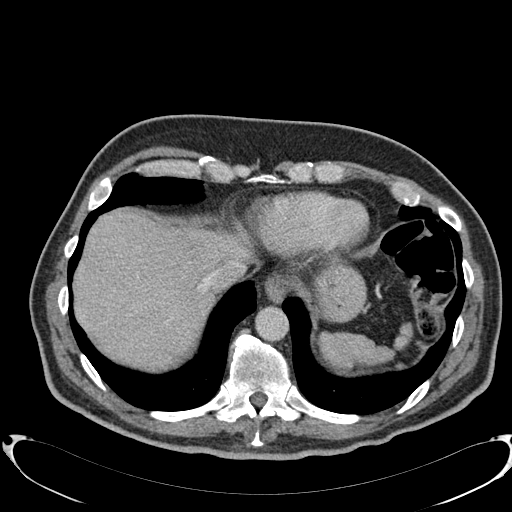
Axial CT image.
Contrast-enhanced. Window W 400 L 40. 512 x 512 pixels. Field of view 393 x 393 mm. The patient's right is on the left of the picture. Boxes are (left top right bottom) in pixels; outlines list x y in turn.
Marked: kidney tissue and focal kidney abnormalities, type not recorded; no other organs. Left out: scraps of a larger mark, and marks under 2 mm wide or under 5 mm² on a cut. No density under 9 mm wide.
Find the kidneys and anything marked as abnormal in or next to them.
No kidney is on this slice, which lies about 6 cm above the level of the kidneys.